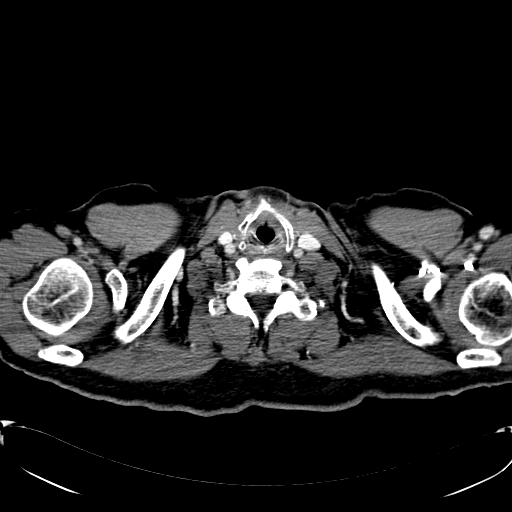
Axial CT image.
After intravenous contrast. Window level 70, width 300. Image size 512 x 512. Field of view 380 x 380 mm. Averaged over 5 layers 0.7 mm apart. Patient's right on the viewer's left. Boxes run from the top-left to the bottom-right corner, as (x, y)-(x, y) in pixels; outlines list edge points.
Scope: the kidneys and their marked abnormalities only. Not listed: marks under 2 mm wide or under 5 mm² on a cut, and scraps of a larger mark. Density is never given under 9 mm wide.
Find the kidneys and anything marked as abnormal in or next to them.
The slice lies above the level of the kidney, by about 28 cm; no kidney tissue is cut.